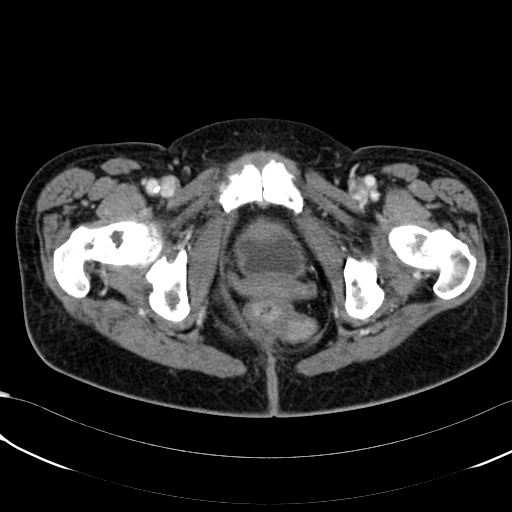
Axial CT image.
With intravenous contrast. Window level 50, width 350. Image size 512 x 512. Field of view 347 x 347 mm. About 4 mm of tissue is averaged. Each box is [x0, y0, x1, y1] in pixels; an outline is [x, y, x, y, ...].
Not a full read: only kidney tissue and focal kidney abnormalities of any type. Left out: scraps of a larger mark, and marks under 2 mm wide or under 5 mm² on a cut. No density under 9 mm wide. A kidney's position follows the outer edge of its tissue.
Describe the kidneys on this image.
The slice lies below the level of the kidneys, by roughly 16 cm; no kidney tissue is cut.